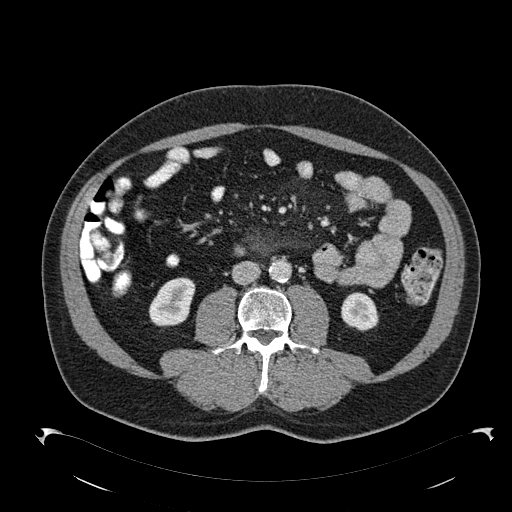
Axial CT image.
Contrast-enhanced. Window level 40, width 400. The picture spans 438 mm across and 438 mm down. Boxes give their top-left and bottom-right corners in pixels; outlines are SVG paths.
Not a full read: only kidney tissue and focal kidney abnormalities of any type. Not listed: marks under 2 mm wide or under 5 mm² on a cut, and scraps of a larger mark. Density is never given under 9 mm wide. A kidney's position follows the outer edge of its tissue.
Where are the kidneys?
Right kidney tissue: x1=148 y1=276 x2=196 y2=327, at the level of its lower third. Left kidney tissue: x1=341 y1=291 x2=380 y2=331, at the level of its lower third.
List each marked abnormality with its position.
No focal abnormality is recorded in either kidney on this cut.